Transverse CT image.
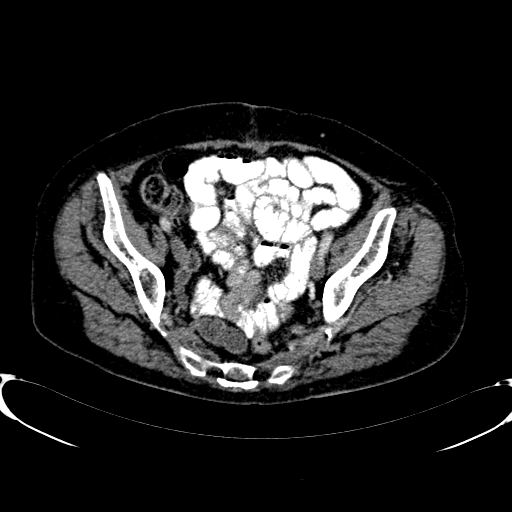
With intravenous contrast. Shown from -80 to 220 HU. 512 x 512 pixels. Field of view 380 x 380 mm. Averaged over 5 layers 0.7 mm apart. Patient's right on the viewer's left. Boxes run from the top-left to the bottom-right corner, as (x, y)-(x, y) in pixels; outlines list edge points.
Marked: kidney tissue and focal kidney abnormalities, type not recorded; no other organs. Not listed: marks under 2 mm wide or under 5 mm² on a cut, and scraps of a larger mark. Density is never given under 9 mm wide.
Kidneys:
This slice is roughly 7 cm below the level of the kidney and shows no kidney.